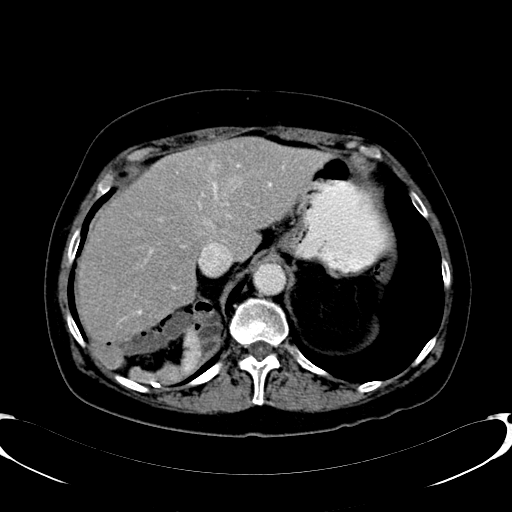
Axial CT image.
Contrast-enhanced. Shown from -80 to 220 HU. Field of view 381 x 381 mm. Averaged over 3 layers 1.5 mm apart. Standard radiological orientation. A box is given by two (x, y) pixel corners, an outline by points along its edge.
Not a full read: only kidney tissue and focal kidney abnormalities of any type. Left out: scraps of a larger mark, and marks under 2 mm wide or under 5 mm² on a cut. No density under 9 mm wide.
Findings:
The slice lies above the level of the kidney, by less than 3 cm; no kidney tissue is cut.